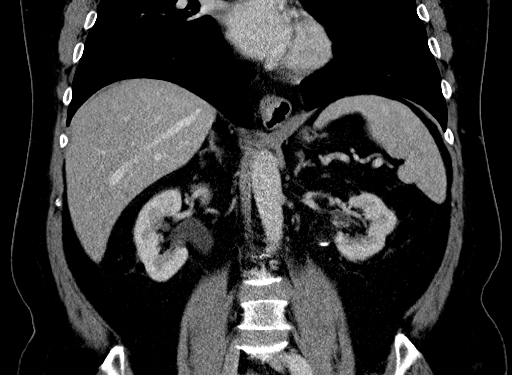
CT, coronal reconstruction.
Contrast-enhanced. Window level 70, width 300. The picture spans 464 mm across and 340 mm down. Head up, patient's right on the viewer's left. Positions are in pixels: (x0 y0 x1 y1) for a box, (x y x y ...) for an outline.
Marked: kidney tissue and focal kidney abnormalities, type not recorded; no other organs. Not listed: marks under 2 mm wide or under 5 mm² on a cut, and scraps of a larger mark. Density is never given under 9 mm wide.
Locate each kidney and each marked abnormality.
Right kidney tissue: in two parts, outline (175 188 180 191 182 207 181 213 177 217 167 217 159 226 157 230 163 237 161 246 159 248 160 252 163 254 178 246 182 246 187 249 188 257 180 269 172 277 164 281 157 281 148 274 138 256 133 229 142 208 159 192) and outline (199 185 206 185 207 186 209 190 209 196 210 197 209 199 202 200 196 196 194 190). Left kidney tissue: outline (361 193 371 193 382 200 385 205 395 214 396 226 387 236 384 247 378 251 374 256 363 260 350 260 343 256 336 246 336 235 346 234 355 239 358 237 363 237 366 234 370 222 360 208 356 208 348 202 351 195 358 195).
No focal abnormality is marked in either kidney on this image.